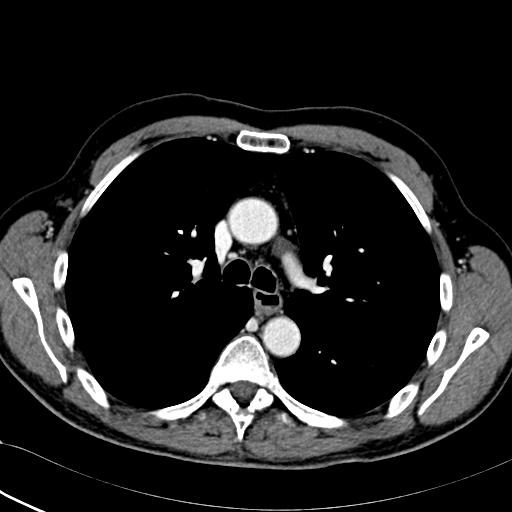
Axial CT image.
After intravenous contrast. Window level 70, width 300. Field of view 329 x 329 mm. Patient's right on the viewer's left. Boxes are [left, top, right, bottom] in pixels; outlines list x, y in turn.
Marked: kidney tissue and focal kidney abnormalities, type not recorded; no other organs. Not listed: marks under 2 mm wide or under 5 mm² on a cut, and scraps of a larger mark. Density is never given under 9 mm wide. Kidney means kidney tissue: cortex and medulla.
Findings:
This slice is about 17 cm above the level of the kidney and shows no kidney.